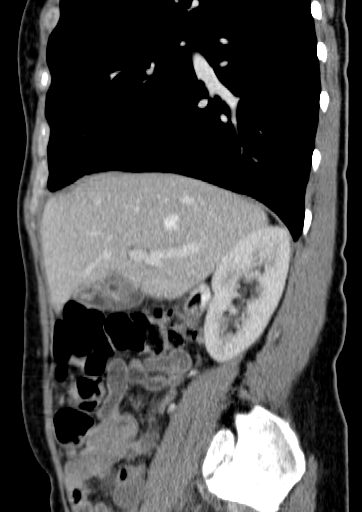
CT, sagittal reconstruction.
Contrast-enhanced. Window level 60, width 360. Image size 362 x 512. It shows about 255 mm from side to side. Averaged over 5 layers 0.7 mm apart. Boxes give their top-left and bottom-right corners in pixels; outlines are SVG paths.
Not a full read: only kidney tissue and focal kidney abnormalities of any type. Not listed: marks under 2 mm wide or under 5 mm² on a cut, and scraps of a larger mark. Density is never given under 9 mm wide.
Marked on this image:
Right kidney tissue: x1=201 y1=224 x2=292 y2=363.
No lesion is recorded in the right kidney on this cut.